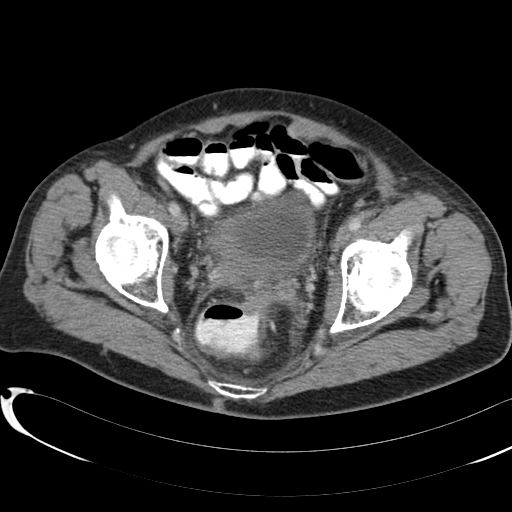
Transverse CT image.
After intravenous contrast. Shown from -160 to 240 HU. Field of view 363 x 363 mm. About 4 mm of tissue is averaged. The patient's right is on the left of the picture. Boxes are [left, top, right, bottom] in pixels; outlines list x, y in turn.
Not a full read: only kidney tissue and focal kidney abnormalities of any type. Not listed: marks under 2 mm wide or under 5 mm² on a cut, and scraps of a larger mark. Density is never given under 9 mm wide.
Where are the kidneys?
The slice lies below the level of the kidneys, by about 10 cm; no kidney tissue is cut.
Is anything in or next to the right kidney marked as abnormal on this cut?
No.
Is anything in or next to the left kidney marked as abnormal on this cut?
No.